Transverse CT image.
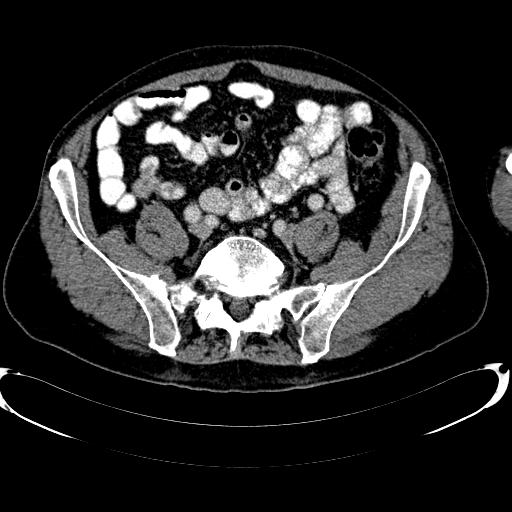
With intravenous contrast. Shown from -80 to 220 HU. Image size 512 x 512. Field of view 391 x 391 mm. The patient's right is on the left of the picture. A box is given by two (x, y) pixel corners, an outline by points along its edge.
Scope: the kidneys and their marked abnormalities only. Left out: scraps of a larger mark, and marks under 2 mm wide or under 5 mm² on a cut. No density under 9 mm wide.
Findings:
No kidney is on this slice, which lies about 6 cm below the level of the kidneys.